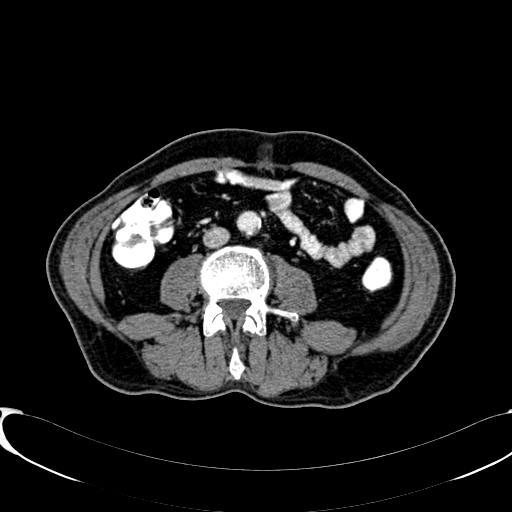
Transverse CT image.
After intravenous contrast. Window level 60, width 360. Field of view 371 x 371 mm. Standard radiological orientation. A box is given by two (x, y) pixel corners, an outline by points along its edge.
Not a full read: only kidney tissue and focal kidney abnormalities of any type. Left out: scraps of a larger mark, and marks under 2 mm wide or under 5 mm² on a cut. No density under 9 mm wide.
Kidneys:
The slice lies below the level of the kidneys, by less than 3 cm; no kidney tissue is cut.